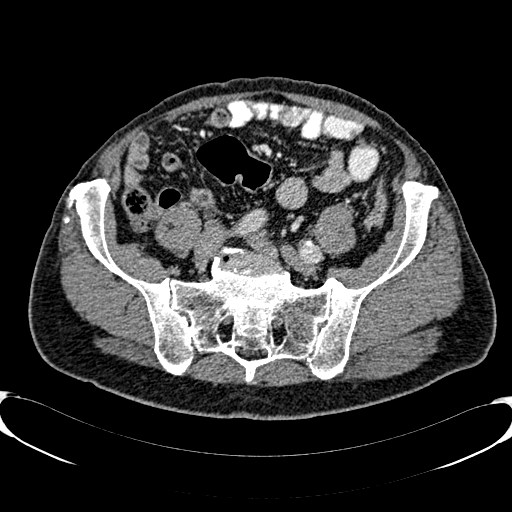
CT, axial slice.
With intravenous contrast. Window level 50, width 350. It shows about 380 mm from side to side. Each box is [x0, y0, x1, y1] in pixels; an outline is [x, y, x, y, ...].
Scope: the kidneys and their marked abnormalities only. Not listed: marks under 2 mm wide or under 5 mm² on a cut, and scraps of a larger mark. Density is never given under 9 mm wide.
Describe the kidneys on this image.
This slice is about 6 cm below the level of the kidneys and shows no kidney.